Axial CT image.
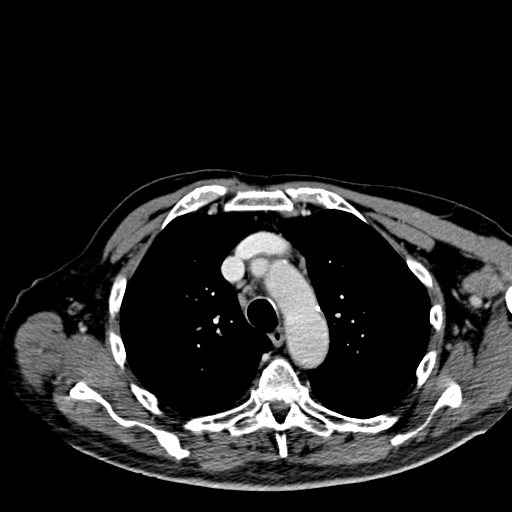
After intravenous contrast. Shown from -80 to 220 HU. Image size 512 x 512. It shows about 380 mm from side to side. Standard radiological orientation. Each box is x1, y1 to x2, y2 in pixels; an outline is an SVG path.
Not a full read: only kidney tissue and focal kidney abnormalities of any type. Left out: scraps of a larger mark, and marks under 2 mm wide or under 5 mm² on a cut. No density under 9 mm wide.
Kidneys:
This slice is about 20 cm above the level of the kidney and shows no kidney.